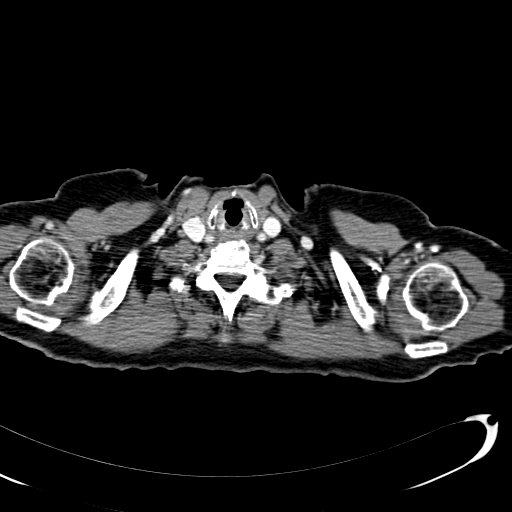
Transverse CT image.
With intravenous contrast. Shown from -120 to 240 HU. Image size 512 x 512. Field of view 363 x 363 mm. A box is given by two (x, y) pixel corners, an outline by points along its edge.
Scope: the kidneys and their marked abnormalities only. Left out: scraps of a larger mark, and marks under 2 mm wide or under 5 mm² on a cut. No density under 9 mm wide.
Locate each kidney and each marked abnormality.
This slice is roughly 27 cm above the level of the kidneys and shows no kidney.